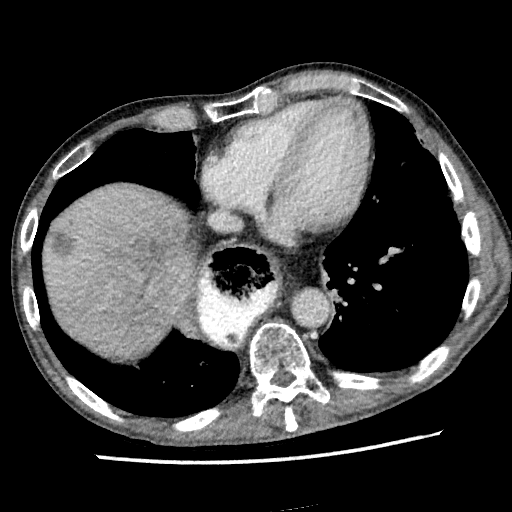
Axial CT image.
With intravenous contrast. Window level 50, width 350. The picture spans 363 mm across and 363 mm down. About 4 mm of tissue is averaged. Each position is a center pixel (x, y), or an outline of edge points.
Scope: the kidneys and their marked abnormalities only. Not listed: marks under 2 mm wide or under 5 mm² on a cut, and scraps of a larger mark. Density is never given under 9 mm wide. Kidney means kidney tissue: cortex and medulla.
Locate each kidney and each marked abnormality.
No kidney is on this slice, which lies roughly 3 cm above the level of the kidneys.